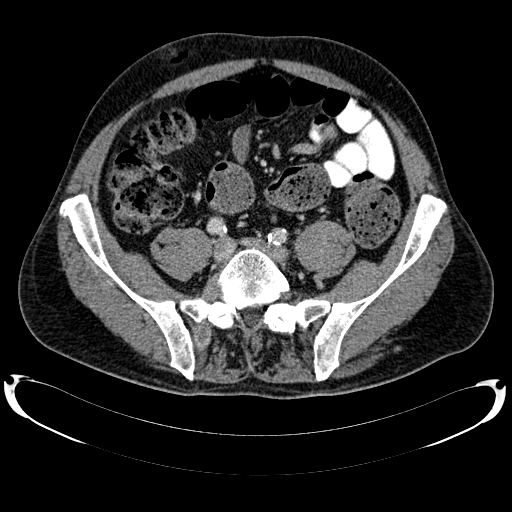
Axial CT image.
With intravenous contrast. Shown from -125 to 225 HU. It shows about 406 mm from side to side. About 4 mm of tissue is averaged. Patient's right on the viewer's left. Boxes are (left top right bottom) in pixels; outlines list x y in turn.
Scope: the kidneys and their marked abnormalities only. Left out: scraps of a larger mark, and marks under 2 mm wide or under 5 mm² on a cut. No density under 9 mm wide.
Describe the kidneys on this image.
This slice is about 6 cm below the level of the kidneys and shows no kidney.